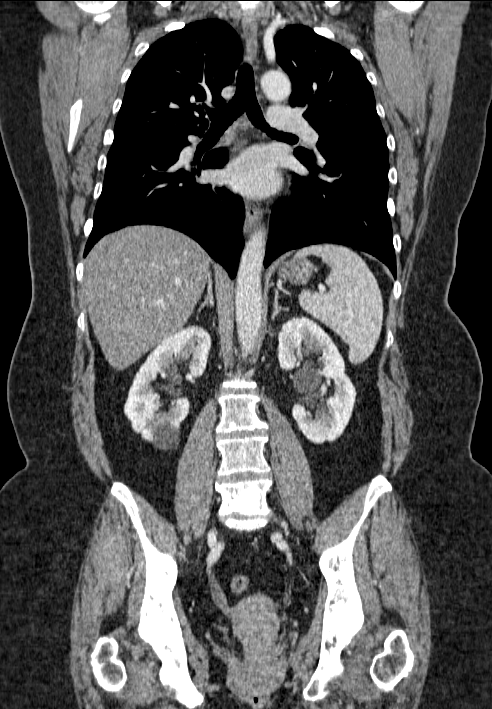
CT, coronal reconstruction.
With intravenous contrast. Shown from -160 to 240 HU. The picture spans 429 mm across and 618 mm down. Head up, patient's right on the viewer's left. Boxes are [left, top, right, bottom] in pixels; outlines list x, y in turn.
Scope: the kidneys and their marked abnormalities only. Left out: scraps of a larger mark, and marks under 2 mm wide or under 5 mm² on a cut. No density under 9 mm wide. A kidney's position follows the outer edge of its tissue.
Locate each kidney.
Right kidney tissue: outline [192, 327, 196, 329, 202, 329, 210, 336, 211, 339, 211, 346, 208, 351, 205, 368, 203, 373, 199, 377, 192, 377, 188, 365, 189, 361, 182, 360, 180, 357, 176, 360, 172, 365, 162, 368, 161, 372, 151, 383, 152, 393, 154, 398, 153, 402, 156, 405, 158, 405, 157, 412, 166, 413, 173, 407, 173, 402, 179, 398, 187, 398, 188, 413, 182, 421, 179, 428, 169, 422, 162, 422, 156, 427, 154, 427, 151, 430, 153, 436, 153, 441, 150, 441, 135, 432, 126, 415, 125, 406, 130, 388, 141, 367, 148, 359, 151, 353, 162, 341, 169, 336, 172, 336, 185, 329, 190, 329]. Left kidney tissue: outline [301, 317, 311, 319, 327, 333, 335, 344, 338, 352, 343, 357, 345, 363, 345, 373, 350, 378, 357, 391, 350, 421, 342, 435, 334, 441, 328, 441, 322, 444, 313, 443, 310, 439, 307, 439, 305, 435, 301, 432, 296, 420, 293, 418, 292, 408, 293, 405, 303, 405, 305, 410, 309, 412, 312, 418, 313, 418, 317, 412, 324, 412, 327, 415, 328, 415, 331, 412, 329, 400, 335, 393, 335, 385, 334, 382, 324, 373, 324, 365, 326, 364, 326, 363, 323, 360, 323, 353, 321, 351, 316, 350, 304, 351, 305, 346, 303, 343, 302, 343, 300, 345, 300, 349, 303, 356, 297, 361, 296, 365, 291, 370, 284, 370, 278, 359, 278, 347, 280, 345, 280, 341, 278, 337, 283, 325, 291, 319, 299, 319].
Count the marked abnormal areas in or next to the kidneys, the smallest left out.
Two.
28 x 25 mm lesion of the right kidney, lower pole, at [150, 421, 182, 452]; about 10 HU inside, lower than the kidney tissue beside it (about 95 HU).
Area marked in the left renal sinus, at [293, 361, 323, 397]; possibly part of the collecting system rather than a lesion; attenuation near 10 HU, lower than the kidney tissue beside it (about 160 HU).